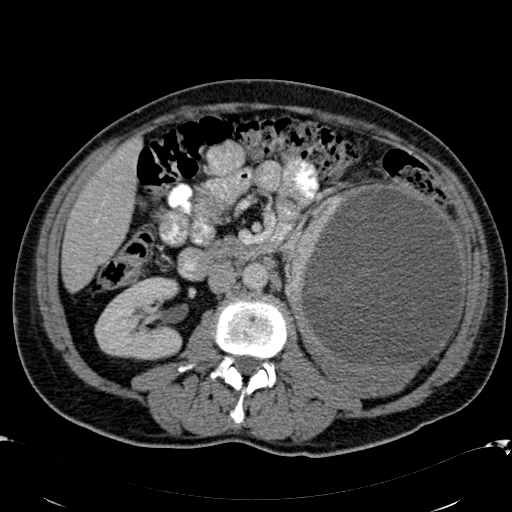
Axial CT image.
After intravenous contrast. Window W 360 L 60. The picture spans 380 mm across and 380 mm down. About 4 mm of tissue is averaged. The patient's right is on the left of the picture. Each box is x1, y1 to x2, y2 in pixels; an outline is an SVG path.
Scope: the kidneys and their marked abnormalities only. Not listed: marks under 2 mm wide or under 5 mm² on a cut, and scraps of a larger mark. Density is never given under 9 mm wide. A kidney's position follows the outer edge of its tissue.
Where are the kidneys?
Right kidney tissue: outline M153 278L173 281L177 287V293L171 298L166 297L157 299L137 313L135 320L136 334L144 337H151L167 330H174L178 333L181 340V346L179 350L176 353L157 358H128L102 351L97 337L94 334V326L97 325L104 312L122 292L145 280Z; the slice crosses its interpolar region. Left kidney tissue: outline M358 185L366 186L356 191L338 205L335 211L327 220L314 242L307 257L301 279L300 300L303 312L317 340L326 350L334 356L348 363L367 368H393L417 365L423 363L402 389L385 396L376 397L358 396L361 394L341 384L320 366L309 351L293 321L287 295L289 266L298 240L314 213L319 206L328 198L342 190Z.
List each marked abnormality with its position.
Focal abnormality of the left kidney, 138 x 126 mm, outline M371 185L399 187L421 194L450 221L459 237L461 248L463 251V257L465 262L466 290L464 301L462 304V310L458 318L457 324L452 336L447 343L427 361L418 365L394 368H366L347 363L333 356L320 345L301 307V278L307 256L314 241L327 219L335 210L338 204L355 191Z; average density 15 HU, near water density.
No focal abnormality is recorded in the right kidney on this cut.